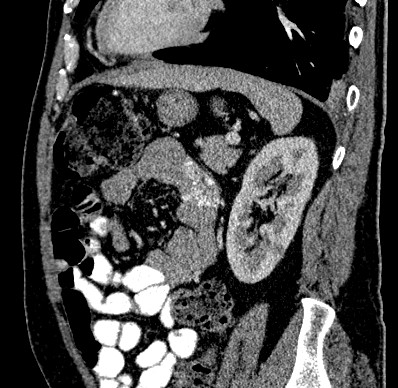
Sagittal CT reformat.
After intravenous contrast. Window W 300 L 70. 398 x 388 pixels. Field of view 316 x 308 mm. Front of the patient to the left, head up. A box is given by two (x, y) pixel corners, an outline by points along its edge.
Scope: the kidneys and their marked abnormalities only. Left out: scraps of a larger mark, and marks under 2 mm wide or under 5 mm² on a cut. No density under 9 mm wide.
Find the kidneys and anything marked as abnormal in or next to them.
The left renal parenchyma is at (224, 135)-(320, 285).
Focal lesion of the left kidney, posterior lower pole, 9 x 6 mm, at (271, 244)-(284, 254).